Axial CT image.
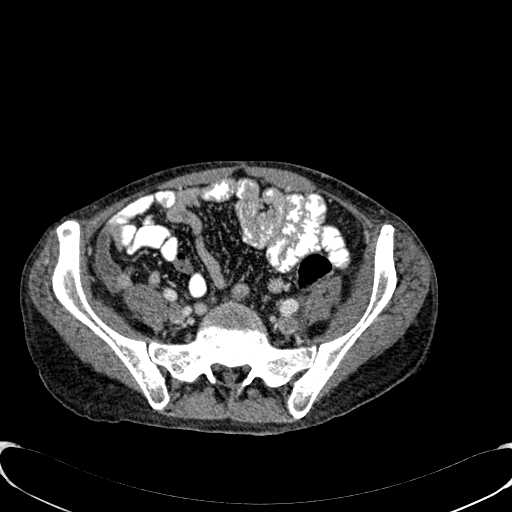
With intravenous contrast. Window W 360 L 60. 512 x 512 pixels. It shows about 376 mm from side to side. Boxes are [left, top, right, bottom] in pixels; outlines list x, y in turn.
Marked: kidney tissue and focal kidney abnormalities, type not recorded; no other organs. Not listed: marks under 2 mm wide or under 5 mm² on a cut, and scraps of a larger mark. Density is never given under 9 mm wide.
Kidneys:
This slice is about 7 cm below the level of the kidneys and shows no kidney.